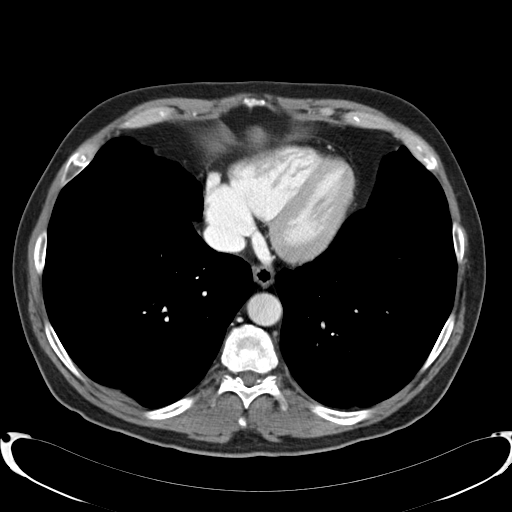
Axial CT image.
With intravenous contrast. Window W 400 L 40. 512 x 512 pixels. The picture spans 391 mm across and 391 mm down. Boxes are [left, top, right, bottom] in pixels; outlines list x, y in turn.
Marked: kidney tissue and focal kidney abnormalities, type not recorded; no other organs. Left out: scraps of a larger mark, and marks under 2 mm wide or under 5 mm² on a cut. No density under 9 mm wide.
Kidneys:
The slice lies above the level of the kidney, by about 9 cm; no kidney tissue is cut.